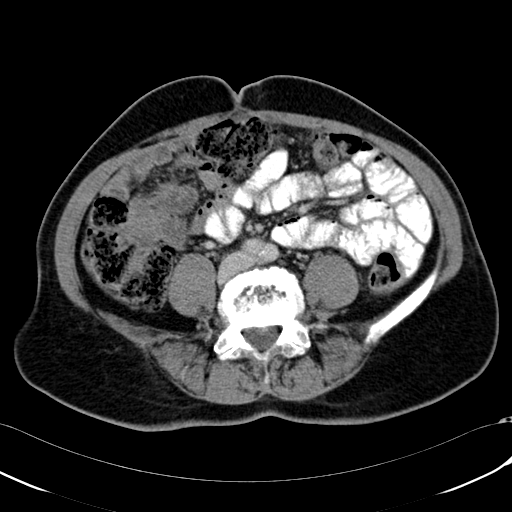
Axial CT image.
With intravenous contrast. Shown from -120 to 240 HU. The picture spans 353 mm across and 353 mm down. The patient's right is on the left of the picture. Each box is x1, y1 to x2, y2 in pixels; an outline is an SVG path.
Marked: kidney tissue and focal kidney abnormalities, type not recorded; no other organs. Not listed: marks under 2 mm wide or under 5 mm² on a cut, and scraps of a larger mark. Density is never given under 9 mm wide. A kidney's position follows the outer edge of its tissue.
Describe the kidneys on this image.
This slice is less than 3 cm below the level of the kidneys and shows no kidney.